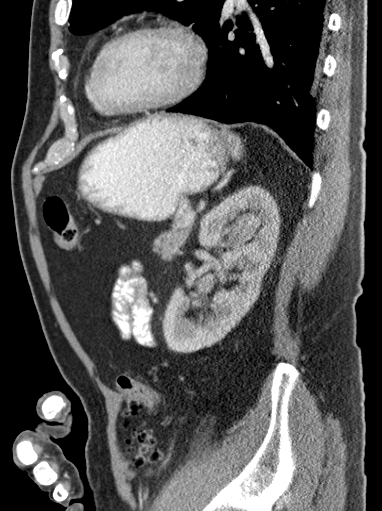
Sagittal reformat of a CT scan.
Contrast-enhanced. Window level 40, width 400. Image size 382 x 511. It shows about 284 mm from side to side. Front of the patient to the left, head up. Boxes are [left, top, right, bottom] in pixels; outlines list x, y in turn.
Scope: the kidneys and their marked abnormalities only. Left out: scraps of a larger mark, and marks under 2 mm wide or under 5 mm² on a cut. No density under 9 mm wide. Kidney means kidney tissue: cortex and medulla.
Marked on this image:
Left kidney tissue: outline [249, 186, 260, 186, 272, 196, 276, 202, 280, 219, 276, 252, 263, 278, 259, 296, 243, 318, 218, 343, 191, 353, 174, 352, 167, 345, 163, 334, 163, 319, 167, 306, 174, 291, 177, 288, 180, 288, 187, 297, 187, 311, 184, 316, 196, 323, 203, 322, 214, 311, 214, 297, 216, 293, 221, 288, 225, 288, 227, 290, 231, 289, 233, 281, 239, 278, 239, 274, 237, 272, 230, 271, 228, 261, 224, 258, 224, 255, 230, 251, 239, 249, 245, 244, 253, 242, 259, 237, 260, 230, 257, 220, 259, 213, 257, 211, 244, 211, 238, 218, 228, 224, 228, 229, 222, 241, 213, 248, 204, 248, 199, 242, 201, 222, 209, 212, 222, 200, 234, 194, 238, 190, 244, 189].
No focal lesion is recorded in the left kidney on this cut.